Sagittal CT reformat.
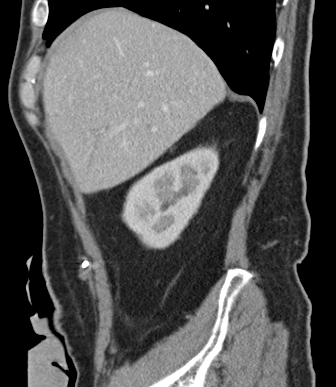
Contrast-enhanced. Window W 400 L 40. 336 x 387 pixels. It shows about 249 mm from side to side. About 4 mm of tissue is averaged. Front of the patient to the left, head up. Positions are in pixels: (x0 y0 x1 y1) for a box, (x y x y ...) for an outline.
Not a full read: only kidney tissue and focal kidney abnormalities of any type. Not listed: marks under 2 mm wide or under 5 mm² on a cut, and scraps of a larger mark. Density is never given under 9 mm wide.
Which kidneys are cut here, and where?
The right renal parenchyma is at (121 144 220 251).
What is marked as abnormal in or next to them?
- The right kidney has a focal lesion of 8 x 6 mm, mid portion, at (158 202 170 213).
- Focal lesion of the right kidney, at (175 193 183 199); under 5 mm on this cut.
- 7 x 4 mm focal lesion of the right kidney, posterior part, at (178 187 188 197).